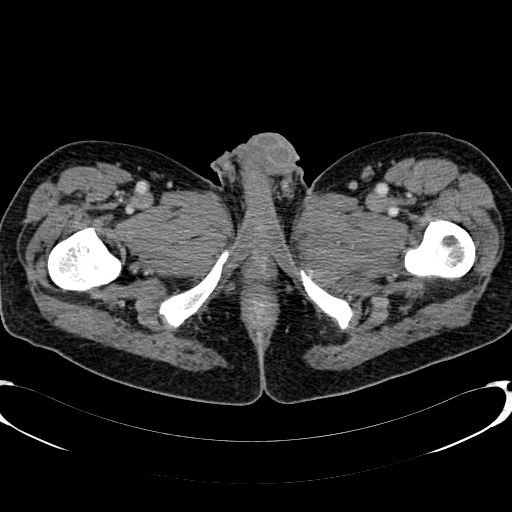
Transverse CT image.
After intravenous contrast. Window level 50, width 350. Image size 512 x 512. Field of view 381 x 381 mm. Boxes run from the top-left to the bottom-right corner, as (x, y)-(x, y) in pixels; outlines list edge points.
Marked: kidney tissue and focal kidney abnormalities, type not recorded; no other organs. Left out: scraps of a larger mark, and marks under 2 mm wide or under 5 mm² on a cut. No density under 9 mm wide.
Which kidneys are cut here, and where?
The slice lies below the level of the kidneys, by about 26 cm; no kidney tissue is cut.
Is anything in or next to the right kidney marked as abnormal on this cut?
No.
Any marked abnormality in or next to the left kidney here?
No.